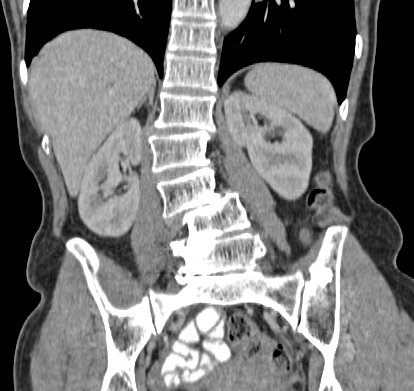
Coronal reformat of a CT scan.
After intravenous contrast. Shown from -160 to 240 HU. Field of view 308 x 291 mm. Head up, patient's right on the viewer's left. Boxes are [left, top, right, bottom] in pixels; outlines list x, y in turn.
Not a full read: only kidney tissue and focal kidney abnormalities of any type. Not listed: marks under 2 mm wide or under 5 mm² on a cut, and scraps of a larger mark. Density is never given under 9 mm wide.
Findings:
Right kidney tissue: outline [127, 119, 138, 119, 141, 125, 142, 161, 138, 165, 132, 165, 127, 158, 122, 154, 120, 156, 118, 164, 123, 175, 129, 175, 131, 173, 135, 173, 137, 175, 139, 181, 139, 188, 141, 190, 141, 198, 137, 211, 136, 220, 132, 226, 120, 238, 103, 238, 92, 232, 82, 222, 82, 219, 79, 214, 78, 200, 80, 190, 83, 186, 83, 175, 90, 159, 108, 137, 114, 132, 118, 125]. Left kidney tissue: outline [238, 91, 243, 91, 254, 97, 265, 99, 270, 103, 273, 103, 277, 107, 280, 107, 285, 111, 289, 111, 295, 115, 309, 131, 313, 139, 312, 169, 308, 187, 299, 198, 295, 200, 286, 200, 280, 197, 254, 169, 249, 157, 248, 150, 245, 147, 239, 145, 235, 141, 228, 127, 227, 120, 225, 117, 224, 105, 226, 102, 226, 97, 231, 93, 236, 93].
No focal abnormality is recorded in either kidney on this cut.